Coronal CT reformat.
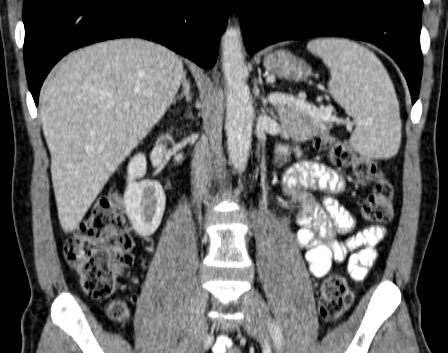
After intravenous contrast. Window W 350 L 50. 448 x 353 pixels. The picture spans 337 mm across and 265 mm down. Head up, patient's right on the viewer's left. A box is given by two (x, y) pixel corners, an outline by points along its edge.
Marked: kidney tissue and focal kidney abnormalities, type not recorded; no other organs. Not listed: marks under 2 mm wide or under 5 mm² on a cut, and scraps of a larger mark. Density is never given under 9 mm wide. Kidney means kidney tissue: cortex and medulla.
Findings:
The right renal parenchyma is at (123, 153)-(167, 237). The left kidney is not seen on this cut.
No focal abnormality is marked in the right kidney on this image.